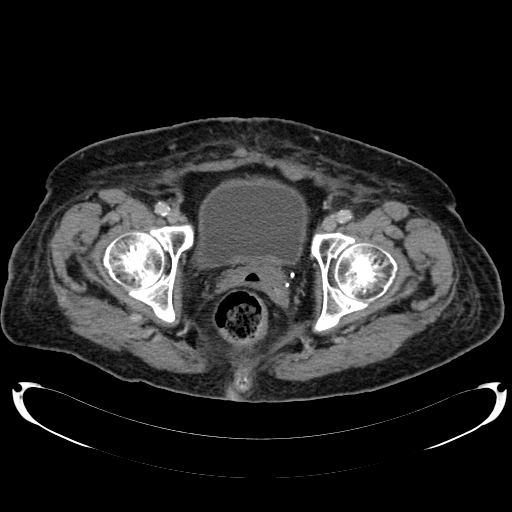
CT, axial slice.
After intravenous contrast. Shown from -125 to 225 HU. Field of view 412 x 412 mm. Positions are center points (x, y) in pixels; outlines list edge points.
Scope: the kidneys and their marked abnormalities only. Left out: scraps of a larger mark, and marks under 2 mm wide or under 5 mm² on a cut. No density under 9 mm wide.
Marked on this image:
This slice is roughly 16 cm below the level of the kidneys and shows no kidney.